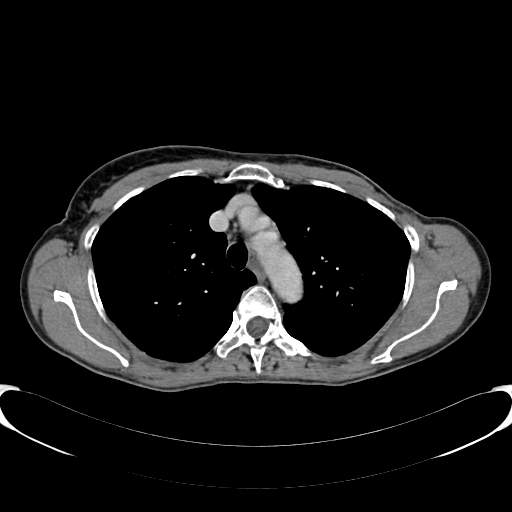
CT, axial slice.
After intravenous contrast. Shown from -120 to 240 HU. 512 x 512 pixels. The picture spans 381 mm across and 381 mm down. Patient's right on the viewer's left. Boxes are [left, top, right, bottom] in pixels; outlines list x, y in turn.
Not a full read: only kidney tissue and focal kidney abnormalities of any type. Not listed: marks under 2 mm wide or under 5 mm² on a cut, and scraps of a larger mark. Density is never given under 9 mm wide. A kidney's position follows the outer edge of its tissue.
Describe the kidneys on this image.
No kidney is on this slice, which lies about 18 cm above the level of the kidneys.